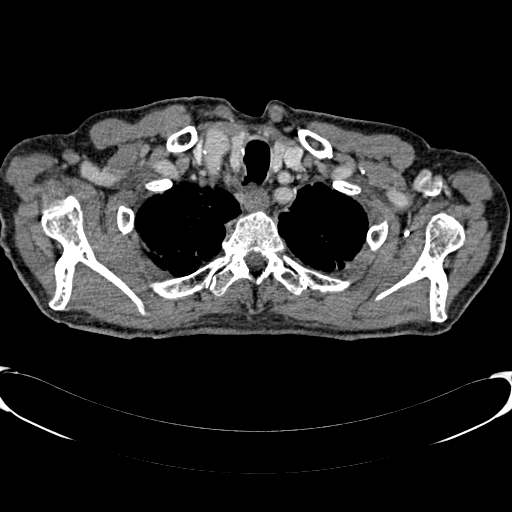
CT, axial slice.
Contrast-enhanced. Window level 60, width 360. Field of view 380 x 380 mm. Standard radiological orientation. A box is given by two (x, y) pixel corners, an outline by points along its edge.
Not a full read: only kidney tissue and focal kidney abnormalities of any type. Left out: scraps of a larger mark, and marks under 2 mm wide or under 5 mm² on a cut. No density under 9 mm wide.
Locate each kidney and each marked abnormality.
No kidney is on this slice, which lies roughly 25 cm above the level of the kidneys.